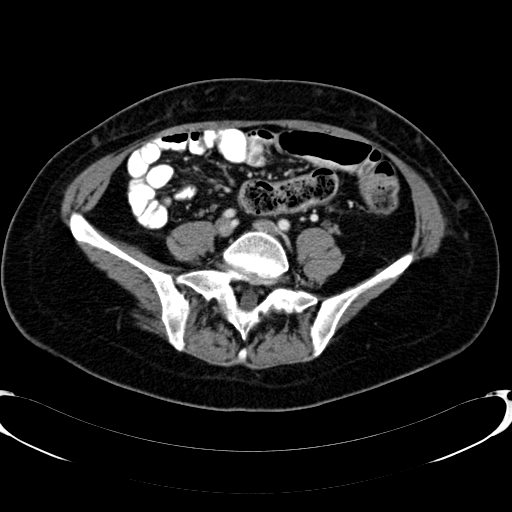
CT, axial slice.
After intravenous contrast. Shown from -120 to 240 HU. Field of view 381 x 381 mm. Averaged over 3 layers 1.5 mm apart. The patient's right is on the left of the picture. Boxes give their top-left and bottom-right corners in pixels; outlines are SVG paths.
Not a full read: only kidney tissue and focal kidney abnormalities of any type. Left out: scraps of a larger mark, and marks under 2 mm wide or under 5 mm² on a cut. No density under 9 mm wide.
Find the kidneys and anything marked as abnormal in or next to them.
No kidney is on this slice, which lies about 4 cm below the level of the kidneys.